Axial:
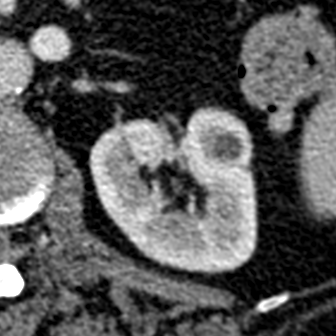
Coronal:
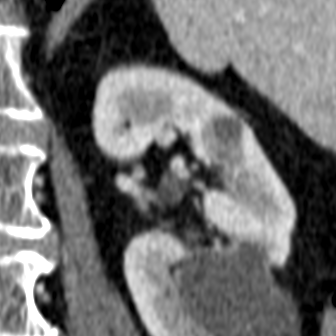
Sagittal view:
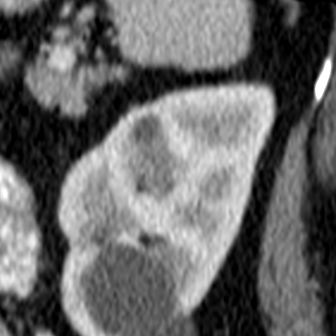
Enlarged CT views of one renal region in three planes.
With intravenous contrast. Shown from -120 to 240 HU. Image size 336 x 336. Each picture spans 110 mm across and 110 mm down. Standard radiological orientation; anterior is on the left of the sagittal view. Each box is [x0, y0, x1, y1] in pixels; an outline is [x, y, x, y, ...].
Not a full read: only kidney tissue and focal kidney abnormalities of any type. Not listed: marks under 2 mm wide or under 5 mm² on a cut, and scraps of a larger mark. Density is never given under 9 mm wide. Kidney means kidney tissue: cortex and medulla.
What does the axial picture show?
Left kidney [85, 105, 260, 276].
- The left kidney has a focal lesion of 11 x 10 mm, anterolateral part, at [209, 130, 244, 164]; mean about 15 HU, close to water in density.
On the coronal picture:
Left kidney tissue: in two parts, outline [134, 64, 142, 64, 149, 68, 177, 73, 180, 76, 191, 78, 213, 95, 218, 96, 225, 104, 234, 108, 239, 115, 238, 118, 218, 118, 211, 126, 214, 137, 225, 145, 237, 145, 241, 138, 242, 125, 246, 123, 250, 126, 265, 156, 271, 162, 278, 176, 282, 179, 288, 194, 294, 202, 296, 216, 292, 250, 284, 268, 286, 293, 278, 289, 273, 282, 272, 266, 267, 257, 267, 253, 256, 243, 244, 242, 233, 247, 222, 247, 219, 245, 217, 230, 215, 226, 208, 221, 208, 194, 217, 190, 223, 184, 218, 179, 217, 171, 208, 168, 197, 159, 183, 133, 175, 133, 171, 141, 153, 142, 139, 157, 131, 160, 114, 160, 100, 150, 96, 135, 92, 129, 92, 116, 99, 83, 105, 74, 116, 72, 120, 69, 126, 69] and outline [145, 234, 169, 237, 190, 251, 190, 255, 183, 259, 184, 263, 182, 265, 173, 266, 171, 267, 178, 271, 175, 280, 179, 285, 176, 290, 176, 299, 187, 308, 189, 312, 188, 317, 192, 321, 202, 329, 209, 330, 213, 335, 152, 335, 146, 328, 134, 305, 126, 269, 126, 252, 128, 247, 136, 239] (partly outside the picture).
- Focal lesion of the left kidney, outline [240, 242, 258, 243, 268, 253, 268, 258, 272, 262, 274, 282, 292, 303, 298, 324, 297, 335, 212, 335, 209, 331, 200, 329, 189, 320, 186, 308, 176, 301, 176, 289, 178, 286, 174, 281, 178, 272, 171, 266, 182, 264, 183, 257, 193, 255, 198, 251, 203, 251, 210, 247, 230, 247]; cut off by the picture's edge.
- The left kidney has a focal lesion of 12 x 11 mm, lateral part, at [209, 115, 245, 148].
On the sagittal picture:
Left kidney tissue: outline [231, 83, 260, 83, 270, 88, 275, 103, 274, 119, 270, 134, 266, 138, 260, 157, 255, 164, 250, 196, 243, 210, 238, 232, 198, 308, 196, 325, 191, 325, 188, 317, 179, 309, 177, 299, 178, 281, 167, 264, 164, 261, 158, 260, 153, 254, 156, 250, 153, 247, 127, 247, 110, 242, 108, 240, 111, 235, 109, 232, 105, 229, 100, 229, 95, 235, 100, 251, 90, 264, 81, 287, 83, 298, 89, 312, 98, 327, 107, 335, 81, 335, 73, 326, 64, 305, 64, 273, 68, 248, 64, 232, 59, 226, 58, 205, 60, 191, 69, 170, 86, 152, 93, 150, 99, 142, 105, 140, 108, 133, 117, 124, 122, 115, 127, 113, 134, 105, 148, 104, 161, 96, 180, 92, 188, 87, 226, 86].
Left renal focal lesion, at [79, 227, 193, 335]; cut off by the picture's edge.
The left kidney has a focal lesion of 10 x 9 mm, anterior part, at [130, 113, 163, 148].
The focal lesion at [209, 130, 244, 164] (axial), [209, 115, 245, 148] (coronal) and [130, 113, 163, 148] (sagittal) is one and the same: left kidney, anterolateral part, at the junction of the interpolar region and upper pole, 10 mm wide, 10 mm deep and 10 mm tall on these cuts.